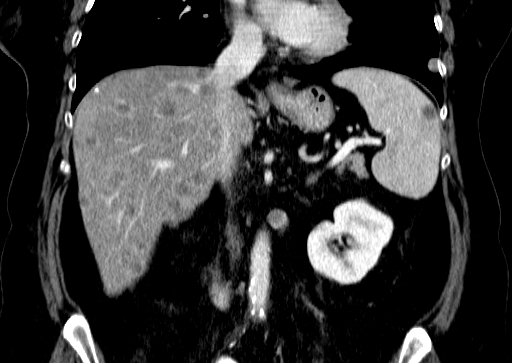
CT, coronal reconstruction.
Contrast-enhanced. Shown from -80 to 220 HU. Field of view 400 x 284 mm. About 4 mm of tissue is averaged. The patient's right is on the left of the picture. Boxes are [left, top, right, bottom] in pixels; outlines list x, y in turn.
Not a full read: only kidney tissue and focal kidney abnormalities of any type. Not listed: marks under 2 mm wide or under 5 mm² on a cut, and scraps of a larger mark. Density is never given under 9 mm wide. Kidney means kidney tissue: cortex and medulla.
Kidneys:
No right kidney on this image. Left kidney tissue: outline [357, 199, 364, 200, 387, 215, 393, 223, 393, 231, 389, 241, 383, 247, 378, 261, 374, 267, 366, 274, 365, 277, 356, 284, 340, 284, 337, 281, 325, 276, 312, 265, 308, 257, 307, 242, 311, 232, 316, 229, 324, 220, 328, 220, 333, 224, 335, 222, 334, 212, 340, 204, 348, 200].